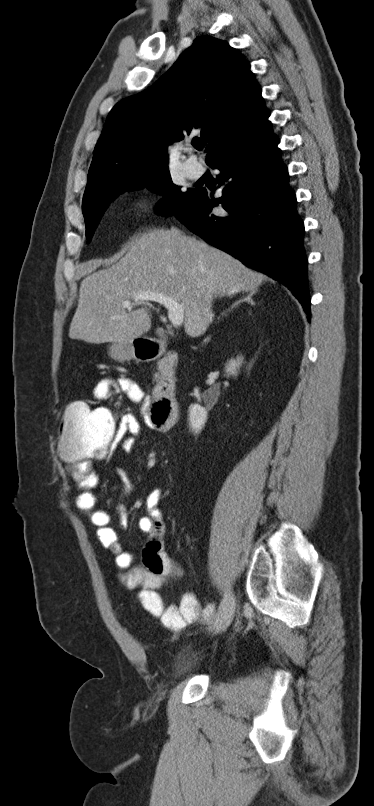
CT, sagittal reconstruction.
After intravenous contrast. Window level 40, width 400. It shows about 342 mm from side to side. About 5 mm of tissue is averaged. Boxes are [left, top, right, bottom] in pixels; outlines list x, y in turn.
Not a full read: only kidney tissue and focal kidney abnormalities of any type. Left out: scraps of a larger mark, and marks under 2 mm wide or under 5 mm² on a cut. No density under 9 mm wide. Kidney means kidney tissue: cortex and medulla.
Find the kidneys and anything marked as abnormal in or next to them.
Right kidney tissue: in two parts, outline [192, 404, 201, 405, 206, 409, 208, 414, 204, 425, 198, 431, 191, 429, 188, 421, 188, 410, 190, 405] and outline [237, 360, 240, 360, 240, 365, 236, 369, 235, 373, 234, 374, 228, 374, 226, 371, 226, 367, 228, 364, 232, 362, 235, 362].
The right kidney shows no marked abnormality here.